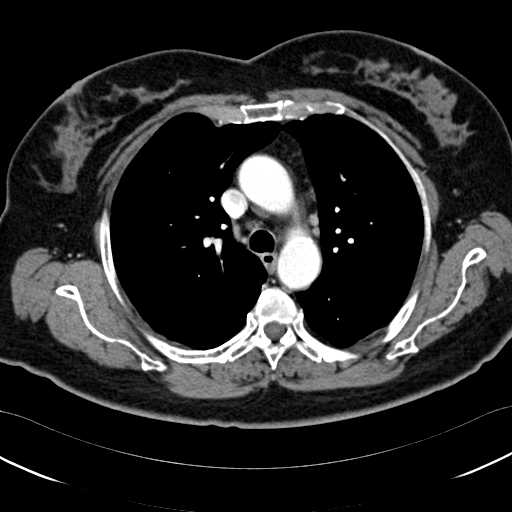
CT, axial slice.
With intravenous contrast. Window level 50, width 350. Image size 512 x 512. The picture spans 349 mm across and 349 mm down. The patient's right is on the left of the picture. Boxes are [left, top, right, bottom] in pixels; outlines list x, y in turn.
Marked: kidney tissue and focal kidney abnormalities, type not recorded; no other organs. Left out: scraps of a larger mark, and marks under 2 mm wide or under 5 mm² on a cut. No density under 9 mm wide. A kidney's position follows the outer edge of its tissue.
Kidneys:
This slice is about 14 cm above the level of the kidneys and shows no kidney.